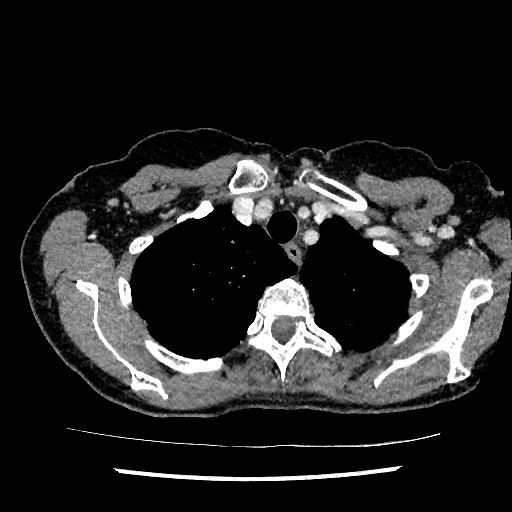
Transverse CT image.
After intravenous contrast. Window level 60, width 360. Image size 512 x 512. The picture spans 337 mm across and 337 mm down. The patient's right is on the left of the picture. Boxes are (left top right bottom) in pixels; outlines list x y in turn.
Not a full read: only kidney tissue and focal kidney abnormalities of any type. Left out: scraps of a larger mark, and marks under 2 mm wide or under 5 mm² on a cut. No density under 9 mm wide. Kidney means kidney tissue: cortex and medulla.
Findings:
The slice lies above the level of the kidneys, by about 24 cm; no kidney tissue is cut.